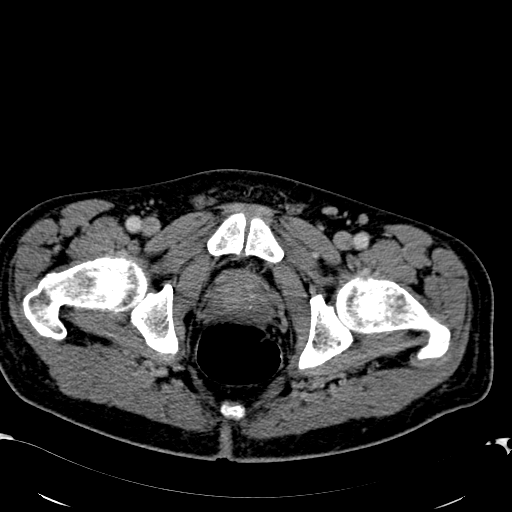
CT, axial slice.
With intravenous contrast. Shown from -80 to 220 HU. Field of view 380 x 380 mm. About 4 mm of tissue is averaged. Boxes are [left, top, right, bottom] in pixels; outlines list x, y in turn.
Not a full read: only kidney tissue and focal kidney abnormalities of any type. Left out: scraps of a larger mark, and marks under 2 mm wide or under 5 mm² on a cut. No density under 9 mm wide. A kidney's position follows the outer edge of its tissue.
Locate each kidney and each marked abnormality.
No kidney is on this slice, which lies about 12 cm below the level of the kidneys.